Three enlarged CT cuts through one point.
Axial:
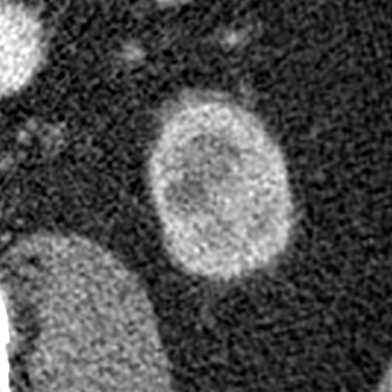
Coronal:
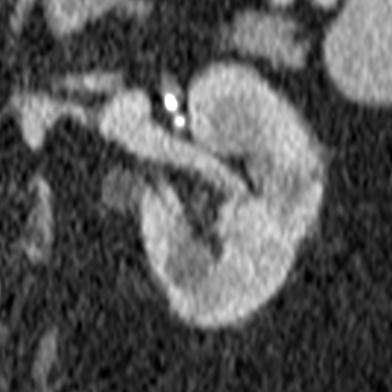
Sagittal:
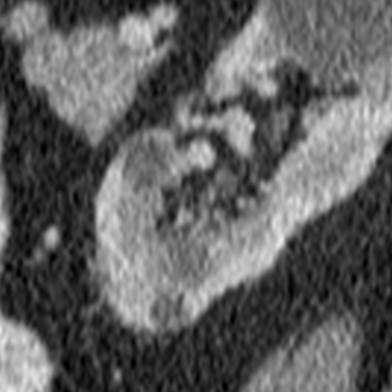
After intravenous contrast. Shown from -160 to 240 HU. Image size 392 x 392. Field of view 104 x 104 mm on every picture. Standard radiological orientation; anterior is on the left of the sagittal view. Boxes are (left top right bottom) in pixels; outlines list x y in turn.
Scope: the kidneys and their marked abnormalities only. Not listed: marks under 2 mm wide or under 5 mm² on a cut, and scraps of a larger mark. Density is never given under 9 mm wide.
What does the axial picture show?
Left kidney (142 92 300 285), at the level of its lower pole.
Lesion of the left kidney, medial part, 12 mm, at (165 174 207 219); about 25 HU inside, hypodense to the adjacent parenchyma (90 HU).
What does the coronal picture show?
Left kidney (139 62 326 333).
Lesion of the left kidney, medial lower pole, 11 mm, at (166 246 207 290). 10 mm lesion of the left kidney, lower pole, at (188 292 218 329). Lesion of the left kidney, at (283 169 309 209); seen only at its margin on this cut.
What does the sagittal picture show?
Left kidney tissue: in three parts, outline (391 54 391 130 382 143 375 163 361 181 345 196 301 228 293 236 278 260 264 275 246 286 234 288 224 293 201 314 198 320 193 319 187 297 168 290 152 298 149 314 151 331 136 331 121 321 104 296 96 248 96 205 102 194 105 177 112 165 117 166 120 177 127 181 135 191 155 192 171 187 174 189 168 201 163 221 165 230 190 231 218 226 247 208 264 194 276 191 282 176 282 168 305 136 311 121 338 97 350 93 344 89 348 76 362 68 374 66), (150 115 191 184) and outline (258 4 263 7 271 31 283 44 293 50 300 61 287 63 277 68 247 89 238 91 233 95 207 95 209 85 219 76 223 61 229 53 238 31 246 25) (partly outside the picture).
The left kidney has a lesion of 18 mm, anterior part, at (113 128 176 194). 13 mm lesion of the left kidney, lower pole, at (147 288 195 335). Lesion of the left kidney, lower pole, 13 mm, at (168 246 218 290). Left renal lesion, at (258 0 391 85); cut off by the picture's edge.
Axial (165 174 207 219), coronal (166 246 207 290) and sagittal (168 246 218 290) show the same lesion: left kidney, medial lower pole, transverse 10 mm, AP 12 mm, craniocaudal 11 mm.